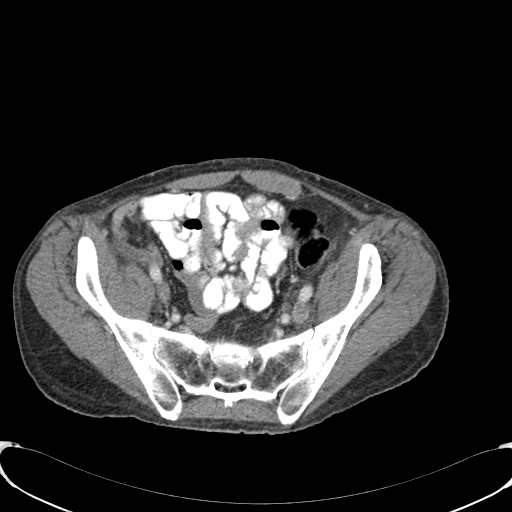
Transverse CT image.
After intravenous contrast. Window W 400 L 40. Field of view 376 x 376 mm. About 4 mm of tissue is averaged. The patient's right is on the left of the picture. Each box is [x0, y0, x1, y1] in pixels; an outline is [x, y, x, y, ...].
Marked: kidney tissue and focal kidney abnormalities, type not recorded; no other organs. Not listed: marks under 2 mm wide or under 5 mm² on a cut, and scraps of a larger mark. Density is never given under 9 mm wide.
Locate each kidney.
The slice lies below the level of the kidneys, by about 9 cm; no kidney tissue is cut.
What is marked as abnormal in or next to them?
None.